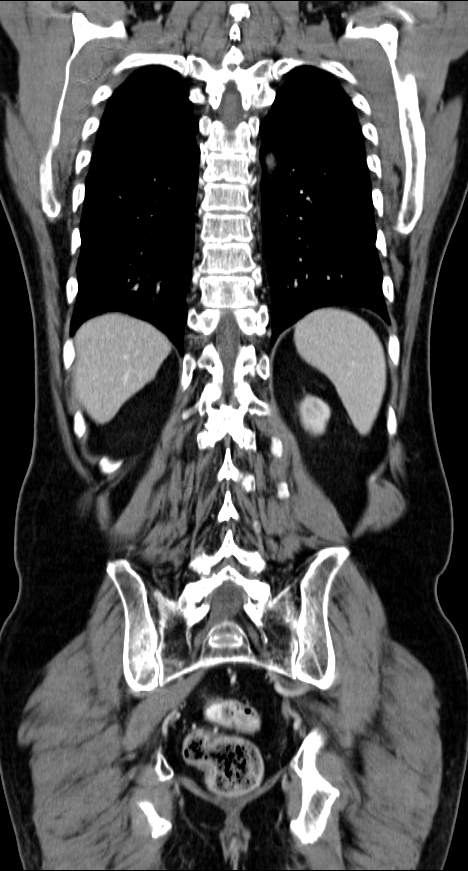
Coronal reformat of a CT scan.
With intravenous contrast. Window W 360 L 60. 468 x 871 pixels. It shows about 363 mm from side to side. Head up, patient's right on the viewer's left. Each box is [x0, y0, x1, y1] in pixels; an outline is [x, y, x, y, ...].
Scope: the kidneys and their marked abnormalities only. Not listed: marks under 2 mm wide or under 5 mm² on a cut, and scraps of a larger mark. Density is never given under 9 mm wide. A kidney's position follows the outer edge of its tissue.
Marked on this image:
The right kidney is not seen on this cut. Left kidney [297, 393, 332, 436].
The left kidney shows no marked abnormality here.